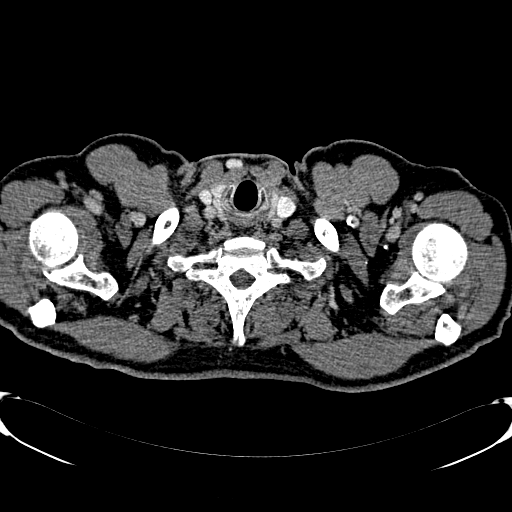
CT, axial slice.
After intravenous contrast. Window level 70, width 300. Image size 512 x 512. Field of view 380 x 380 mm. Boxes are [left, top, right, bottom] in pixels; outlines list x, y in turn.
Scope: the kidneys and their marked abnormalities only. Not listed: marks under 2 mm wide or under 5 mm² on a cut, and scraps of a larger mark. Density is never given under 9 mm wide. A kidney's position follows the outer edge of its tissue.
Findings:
No kidney is on this slice, which lies about 29 cm above the level of the kidneys.